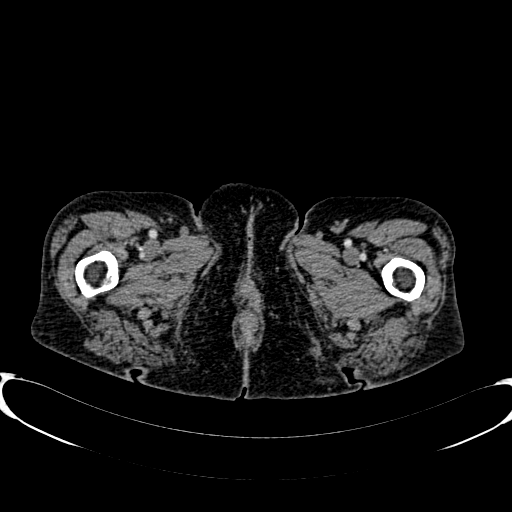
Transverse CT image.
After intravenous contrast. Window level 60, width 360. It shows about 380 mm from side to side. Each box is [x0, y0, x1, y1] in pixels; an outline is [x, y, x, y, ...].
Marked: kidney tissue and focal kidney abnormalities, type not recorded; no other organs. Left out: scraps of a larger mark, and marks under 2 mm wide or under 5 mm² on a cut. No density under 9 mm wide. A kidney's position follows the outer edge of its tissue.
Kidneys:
The slice lies below the level of the kidney, by about 20 cm; no kidney tissue is cut.